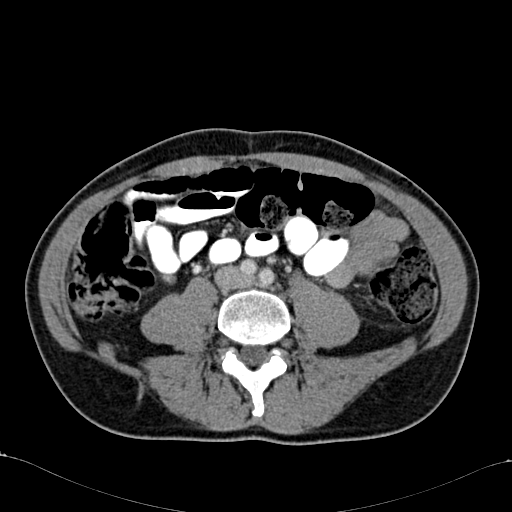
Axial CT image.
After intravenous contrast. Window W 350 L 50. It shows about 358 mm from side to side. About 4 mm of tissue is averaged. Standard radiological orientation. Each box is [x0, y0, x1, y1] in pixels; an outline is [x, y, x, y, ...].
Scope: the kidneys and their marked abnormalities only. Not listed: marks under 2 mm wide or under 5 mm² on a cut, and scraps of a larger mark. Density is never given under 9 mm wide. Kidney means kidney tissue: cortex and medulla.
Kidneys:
This slice is less than 3 cm below the level of the kidney and shows no kidney.